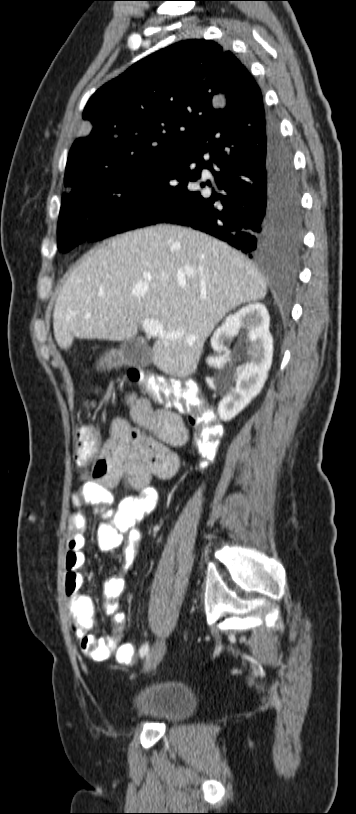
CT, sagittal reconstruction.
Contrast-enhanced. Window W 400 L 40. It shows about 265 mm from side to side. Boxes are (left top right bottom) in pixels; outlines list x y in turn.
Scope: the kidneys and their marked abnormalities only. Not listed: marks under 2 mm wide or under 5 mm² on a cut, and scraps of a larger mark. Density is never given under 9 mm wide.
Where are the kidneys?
Right kidney (209 300 275 423).
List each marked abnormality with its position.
No focal abnormality is marked in the right kidney on this image.